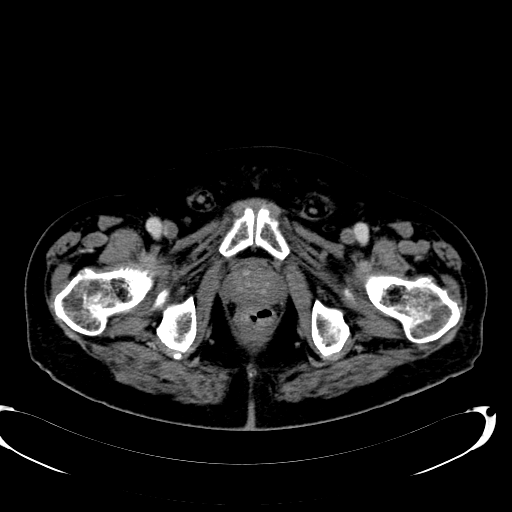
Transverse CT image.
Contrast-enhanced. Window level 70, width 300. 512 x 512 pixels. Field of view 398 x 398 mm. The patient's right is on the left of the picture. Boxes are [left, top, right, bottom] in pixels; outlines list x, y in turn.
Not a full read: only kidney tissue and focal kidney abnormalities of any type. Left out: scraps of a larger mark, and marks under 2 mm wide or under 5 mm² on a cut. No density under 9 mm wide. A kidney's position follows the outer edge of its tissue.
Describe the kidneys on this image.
The slice lies below the level of the kidneys, by roughly 21 cm; no kidney tissue is cut.